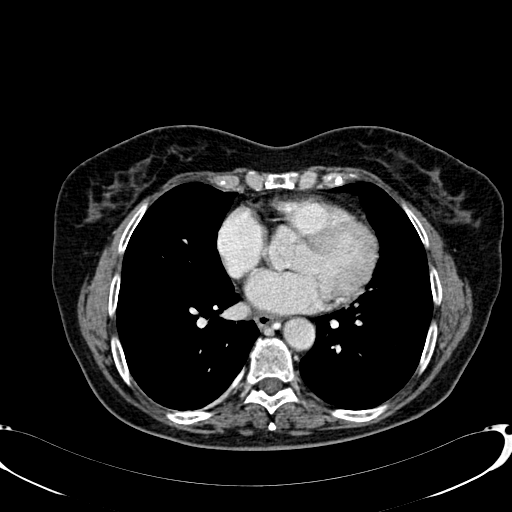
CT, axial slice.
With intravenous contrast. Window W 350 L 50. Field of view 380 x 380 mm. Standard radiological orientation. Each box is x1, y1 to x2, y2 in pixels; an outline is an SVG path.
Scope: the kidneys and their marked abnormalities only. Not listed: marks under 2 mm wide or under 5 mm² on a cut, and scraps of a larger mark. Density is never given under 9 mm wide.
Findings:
No kidney is on this slice, which lies about 10 cm above the level of the kidneys.